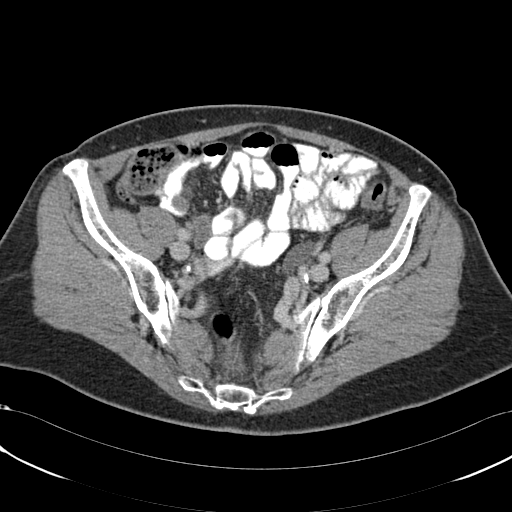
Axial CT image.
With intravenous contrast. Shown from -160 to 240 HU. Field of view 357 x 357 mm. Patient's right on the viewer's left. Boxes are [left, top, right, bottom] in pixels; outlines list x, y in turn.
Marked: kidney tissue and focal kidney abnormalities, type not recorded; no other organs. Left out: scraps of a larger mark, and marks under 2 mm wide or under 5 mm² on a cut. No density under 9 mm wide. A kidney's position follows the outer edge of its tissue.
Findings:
This slice is about 6 cm below the level of the kidneys and shows no kidney.